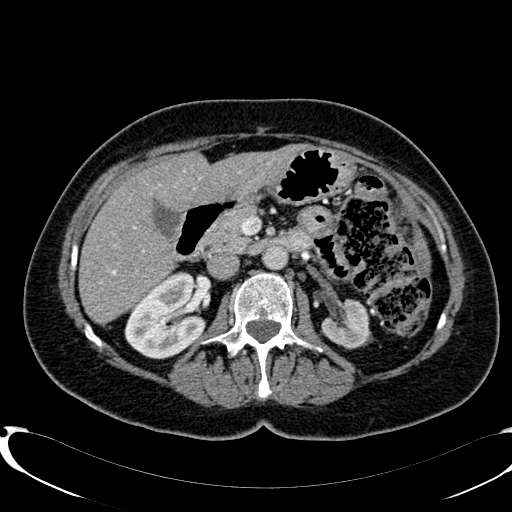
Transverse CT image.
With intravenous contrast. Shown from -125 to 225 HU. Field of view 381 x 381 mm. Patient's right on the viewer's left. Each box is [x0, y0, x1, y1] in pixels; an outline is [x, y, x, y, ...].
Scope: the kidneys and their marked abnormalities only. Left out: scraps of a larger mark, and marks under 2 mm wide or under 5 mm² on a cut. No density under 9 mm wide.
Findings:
Right kidney tissue: [123, 271, 208, 359]; the slice crosses its mid portion. Left kidney [319, 296, 372, 350].
No focal abnormality is marked in either kidney on this image.